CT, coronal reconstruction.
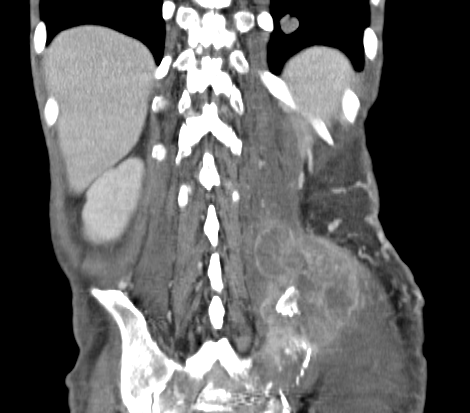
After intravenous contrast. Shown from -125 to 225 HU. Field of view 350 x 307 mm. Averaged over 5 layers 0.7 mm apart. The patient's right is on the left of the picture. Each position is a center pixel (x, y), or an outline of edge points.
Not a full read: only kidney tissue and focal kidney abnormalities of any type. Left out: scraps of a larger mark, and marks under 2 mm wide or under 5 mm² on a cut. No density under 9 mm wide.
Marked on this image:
Right kidney tissue: outline (132, 158) (137, 158) (141, 161) (143, 167) (143, 171) (140, 176) (142, 180) (141, 191) (137, 196) (134, 211) (130, 219) (118, 235) (109, 240) (105, 244) (92, 243) (85, 233) (85, 223) (83, 221) (83, 211) (88, 199) (88, 190) (95, 181) (104, 173) (118, 167) (125, 160). The left kidney is not seen on this cut.
The right kidney shows no marked lesion here.